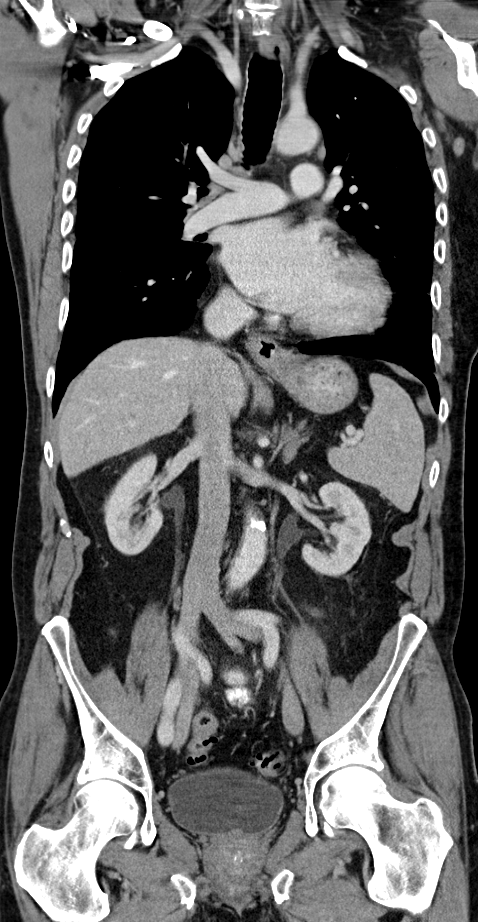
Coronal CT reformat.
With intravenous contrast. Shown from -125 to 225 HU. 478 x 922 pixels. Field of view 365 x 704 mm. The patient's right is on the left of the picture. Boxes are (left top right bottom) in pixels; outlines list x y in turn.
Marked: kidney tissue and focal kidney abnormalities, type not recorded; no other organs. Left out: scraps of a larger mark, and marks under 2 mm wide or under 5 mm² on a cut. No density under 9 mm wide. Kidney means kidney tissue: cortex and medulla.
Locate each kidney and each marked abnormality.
The right renal parenchyma is at (103 452 165 557). Left kidney (301 479 373 578).
No focal lesion is recorded in the right kidney on this cut.